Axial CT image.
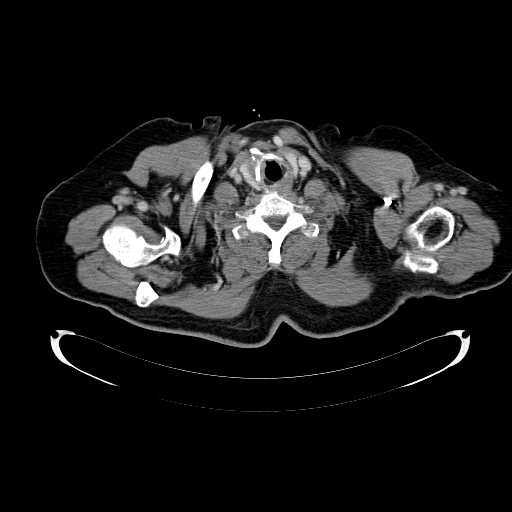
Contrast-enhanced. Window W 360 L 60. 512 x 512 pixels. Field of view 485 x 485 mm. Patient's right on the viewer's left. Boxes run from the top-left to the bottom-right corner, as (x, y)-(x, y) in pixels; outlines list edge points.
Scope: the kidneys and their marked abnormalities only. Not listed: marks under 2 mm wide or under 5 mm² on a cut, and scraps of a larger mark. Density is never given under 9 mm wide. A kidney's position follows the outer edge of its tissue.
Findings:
No kidney is on this slice, which lies roughly 28 cm above the level of the kidneys.